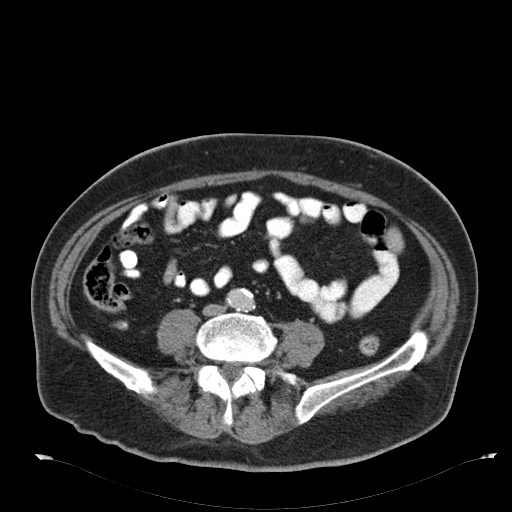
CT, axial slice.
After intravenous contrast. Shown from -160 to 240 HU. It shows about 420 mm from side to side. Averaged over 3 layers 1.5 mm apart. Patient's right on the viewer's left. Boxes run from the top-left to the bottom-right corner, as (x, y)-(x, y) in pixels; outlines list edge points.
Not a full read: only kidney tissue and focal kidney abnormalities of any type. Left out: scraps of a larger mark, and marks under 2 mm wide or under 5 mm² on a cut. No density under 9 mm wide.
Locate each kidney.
No kidney is on this slice, which lies about 5 cm below the level of the kidneys.
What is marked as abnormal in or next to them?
None.